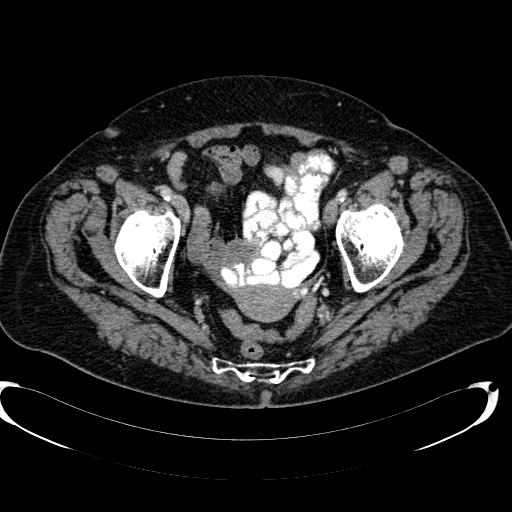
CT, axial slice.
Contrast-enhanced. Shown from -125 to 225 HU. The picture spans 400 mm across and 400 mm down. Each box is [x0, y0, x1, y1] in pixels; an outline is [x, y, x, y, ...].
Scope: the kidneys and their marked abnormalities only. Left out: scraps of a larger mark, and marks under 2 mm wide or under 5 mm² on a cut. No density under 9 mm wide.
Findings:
No kidney is on this slice, which lies roughly 11 cm below the level of the kidneys.